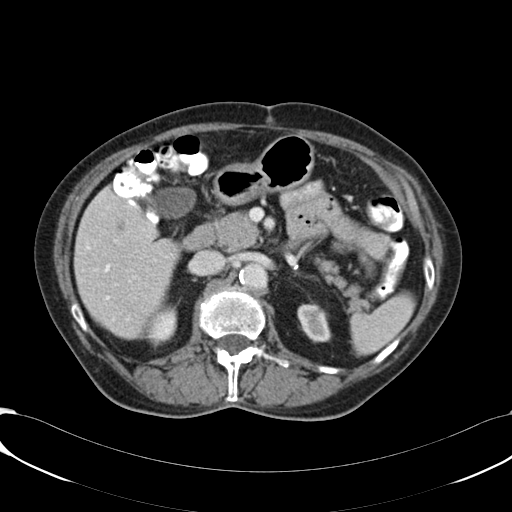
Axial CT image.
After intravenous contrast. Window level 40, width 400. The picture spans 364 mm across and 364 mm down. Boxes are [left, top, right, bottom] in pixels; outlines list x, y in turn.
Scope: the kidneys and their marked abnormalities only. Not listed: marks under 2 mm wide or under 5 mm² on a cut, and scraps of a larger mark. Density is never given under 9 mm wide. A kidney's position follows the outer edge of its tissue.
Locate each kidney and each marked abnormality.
Right kidney tissue: [151, 309, 178, 343]; the slice crosses its upper pole. The left renal parenchyma is at [296, 303, 332, 344], cut through its upper pole.
No abnormality is recorded in either kidney on this cut.